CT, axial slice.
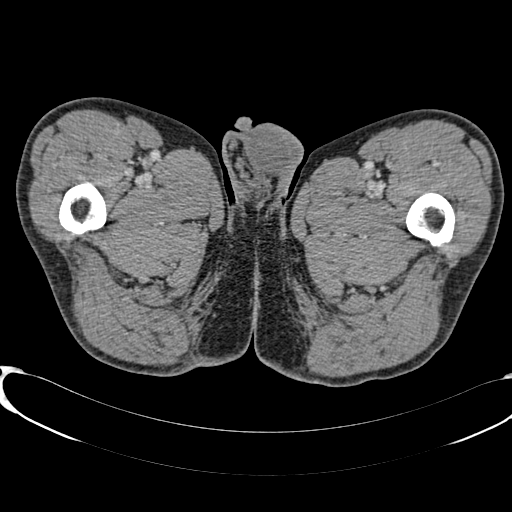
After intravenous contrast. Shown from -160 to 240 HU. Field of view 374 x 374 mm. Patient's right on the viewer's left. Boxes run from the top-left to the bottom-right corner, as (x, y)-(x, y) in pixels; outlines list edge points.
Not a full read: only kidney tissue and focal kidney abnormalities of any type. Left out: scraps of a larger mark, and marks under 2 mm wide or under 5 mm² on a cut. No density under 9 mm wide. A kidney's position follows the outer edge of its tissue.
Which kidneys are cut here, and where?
This slice is about 28 cm below the level of the kidneys and shows no kidney.
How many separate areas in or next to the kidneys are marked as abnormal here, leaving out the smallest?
None.